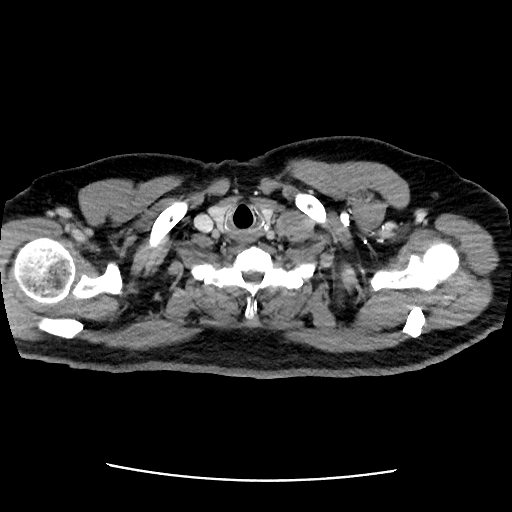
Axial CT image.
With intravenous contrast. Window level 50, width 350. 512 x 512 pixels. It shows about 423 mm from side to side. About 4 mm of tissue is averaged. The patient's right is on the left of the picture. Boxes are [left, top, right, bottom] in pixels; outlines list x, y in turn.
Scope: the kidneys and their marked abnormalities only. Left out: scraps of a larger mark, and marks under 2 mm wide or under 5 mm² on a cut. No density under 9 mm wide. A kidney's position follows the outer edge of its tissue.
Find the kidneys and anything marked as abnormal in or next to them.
No kidney is on this slice, which lies roughly 28 cm above the level of the kidneys.